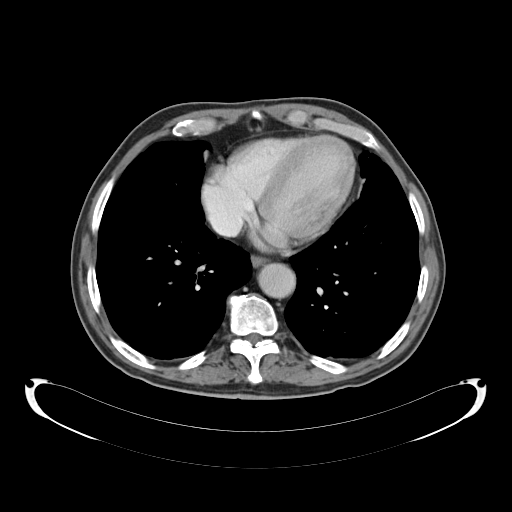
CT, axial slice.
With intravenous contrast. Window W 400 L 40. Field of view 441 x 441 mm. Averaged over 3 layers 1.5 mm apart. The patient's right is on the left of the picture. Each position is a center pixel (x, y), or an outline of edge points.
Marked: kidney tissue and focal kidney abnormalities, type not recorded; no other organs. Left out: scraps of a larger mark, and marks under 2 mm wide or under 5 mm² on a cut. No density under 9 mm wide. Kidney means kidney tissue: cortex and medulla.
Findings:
The slice lies above the level of the kidneys, by roughly 7 cm; no kidney tissue is cut.